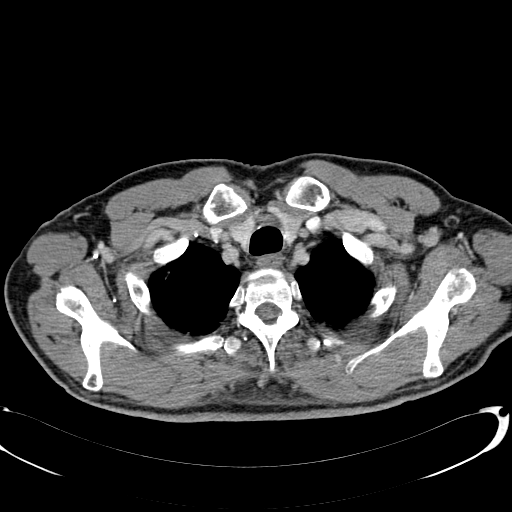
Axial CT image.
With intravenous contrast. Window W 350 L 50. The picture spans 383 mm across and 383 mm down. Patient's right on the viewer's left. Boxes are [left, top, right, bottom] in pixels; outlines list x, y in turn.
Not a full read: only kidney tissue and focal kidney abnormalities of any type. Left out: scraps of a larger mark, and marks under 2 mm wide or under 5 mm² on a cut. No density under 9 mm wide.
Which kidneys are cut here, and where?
This slice is about 28 cm above the level of the kidneys and shows no kidney.
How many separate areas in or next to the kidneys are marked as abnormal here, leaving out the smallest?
None.